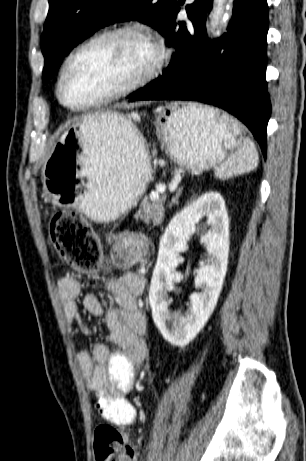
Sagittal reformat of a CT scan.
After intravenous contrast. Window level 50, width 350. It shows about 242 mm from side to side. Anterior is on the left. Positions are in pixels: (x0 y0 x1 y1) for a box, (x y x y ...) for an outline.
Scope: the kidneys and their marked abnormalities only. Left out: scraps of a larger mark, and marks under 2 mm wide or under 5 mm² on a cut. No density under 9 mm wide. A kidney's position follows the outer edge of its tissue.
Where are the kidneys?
Left kidney tissue: outline (206 192 219 192 224 199 225 205 227 207 229 216 229 254 227 273 224 278 223 286 221 288 218 301 209 319 205 323 200 332 192 339 192 341 183 349 179 349 168 343 162 337 160 331 158 330 153 320 152 308 149 305 149 288 152 281 153 271 157 263 158 253 160 251 162 235 165 232 168 224 172 218 186 205 188 205 200 195 203 195).
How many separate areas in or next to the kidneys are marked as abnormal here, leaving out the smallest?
One.
1.2 x 0.7 cm focal abnormality of the left kidney, anterior lower pole, at (164 316 176 333).